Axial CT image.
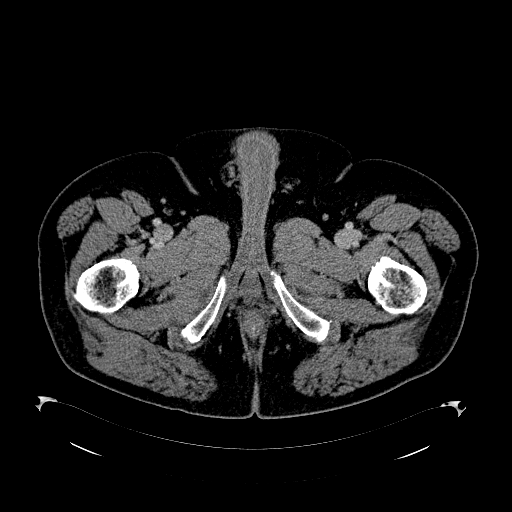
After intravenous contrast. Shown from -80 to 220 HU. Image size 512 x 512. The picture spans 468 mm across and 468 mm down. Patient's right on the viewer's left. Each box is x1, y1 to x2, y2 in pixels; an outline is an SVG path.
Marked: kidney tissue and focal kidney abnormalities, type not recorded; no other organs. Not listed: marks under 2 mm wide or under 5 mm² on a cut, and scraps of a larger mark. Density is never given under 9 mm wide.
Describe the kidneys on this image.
The slice lies below the level of the kidneys, by about 27 cm; no kidney tissue is cut.